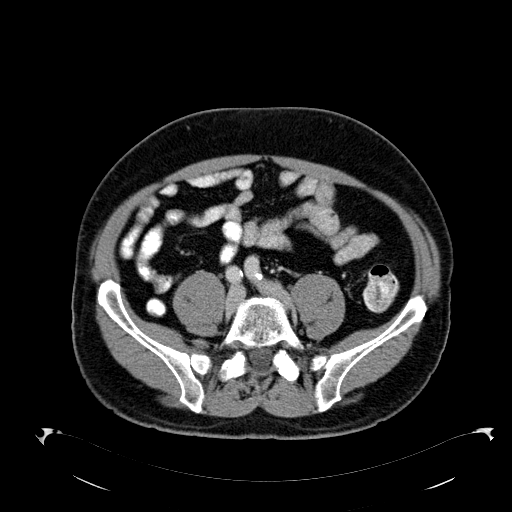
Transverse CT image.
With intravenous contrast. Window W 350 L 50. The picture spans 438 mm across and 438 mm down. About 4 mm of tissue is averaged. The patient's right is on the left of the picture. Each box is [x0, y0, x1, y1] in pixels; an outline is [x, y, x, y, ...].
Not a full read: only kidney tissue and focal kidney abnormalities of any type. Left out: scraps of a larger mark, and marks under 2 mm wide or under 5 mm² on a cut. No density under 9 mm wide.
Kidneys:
This slice is about 4 cm below the level of the kidneys and shows no kidney.